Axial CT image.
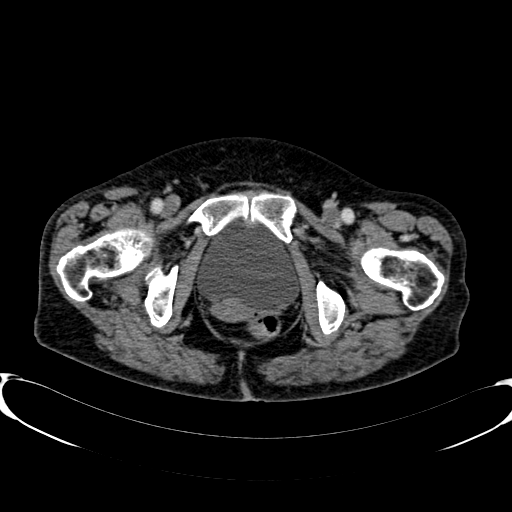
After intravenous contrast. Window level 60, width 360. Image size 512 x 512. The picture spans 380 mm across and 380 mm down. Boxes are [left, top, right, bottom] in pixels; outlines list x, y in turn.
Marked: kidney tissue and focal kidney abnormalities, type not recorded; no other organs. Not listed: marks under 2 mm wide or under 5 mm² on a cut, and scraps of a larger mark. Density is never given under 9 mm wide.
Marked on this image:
This slice is roughly 15 cm below the level of the kidney and shows no kidney.